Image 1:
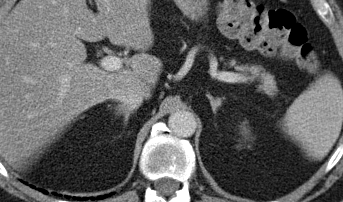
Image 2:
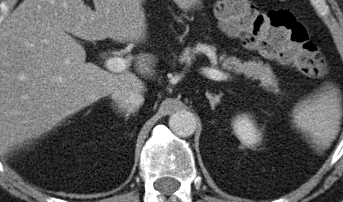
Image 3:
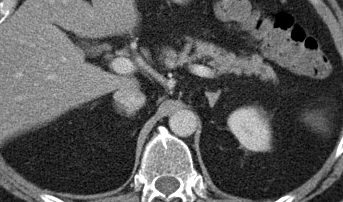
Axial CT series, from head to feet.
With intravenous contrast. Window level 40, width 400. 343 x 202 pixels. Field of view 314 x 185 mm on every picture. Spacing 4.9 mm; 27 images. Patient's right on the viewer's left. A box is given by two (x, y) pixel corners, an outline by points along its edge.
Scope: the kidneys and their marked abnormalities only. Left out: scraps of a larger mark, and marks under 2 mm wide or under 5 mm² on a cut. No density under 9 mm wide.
The left kidney comes into view on image 2. No abnormality is marked on images 1 to 3.
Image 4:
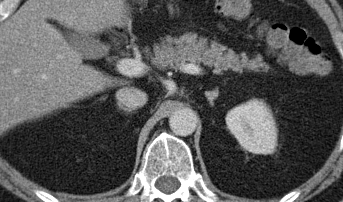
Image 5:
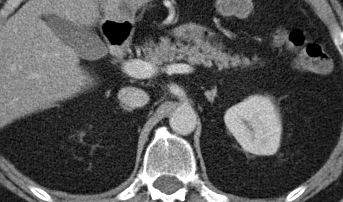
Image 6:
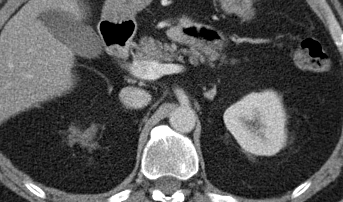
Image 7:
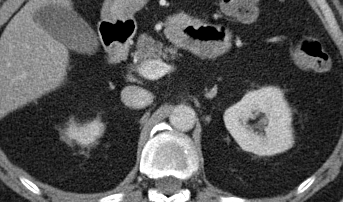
The right kidney comes into view on image 7. Image 5: left kidney (223, 93)-(283, 158). No abnormality is marked on images 4 to 7.
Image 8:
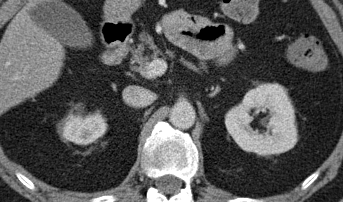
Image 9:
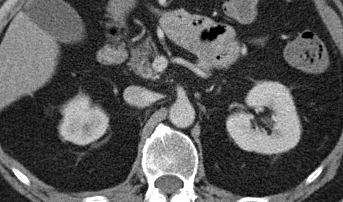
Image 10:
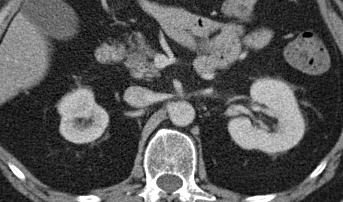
On image 8, right kidney (60, 112)-(109, 147) and left kidney (223, 81)-(300, 157). No abnormality is marked on images 8 to 10.
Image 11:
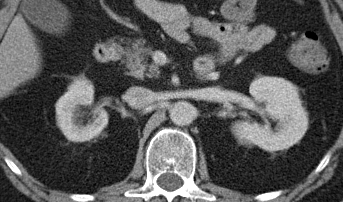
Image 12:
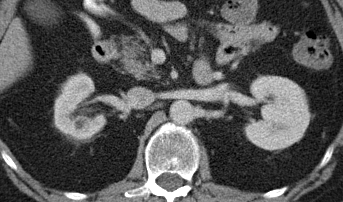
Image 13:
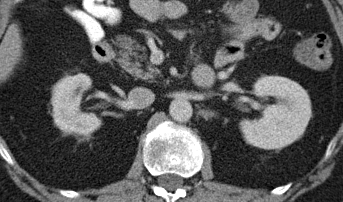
On image 11, right kidney (54, 78)-(110, 144) and left kidney (230, 74)-(311, 154). Images 11 to 13: no abnormality recorded.
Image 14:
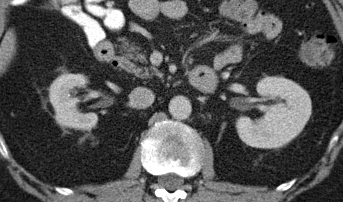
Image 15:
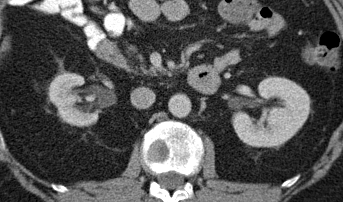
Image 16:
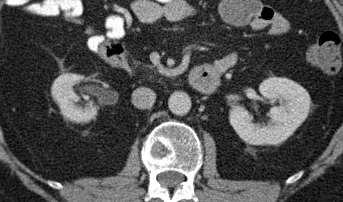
Image 15: right kidney (47, 72)-(100, 129) and left kidney (230, 75)-(312, 150). No abnormality is marked on images 14 to 16.
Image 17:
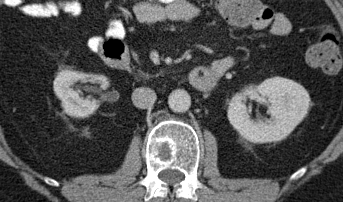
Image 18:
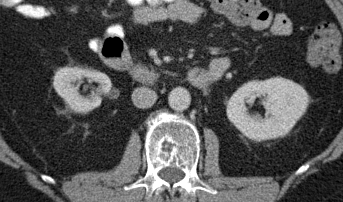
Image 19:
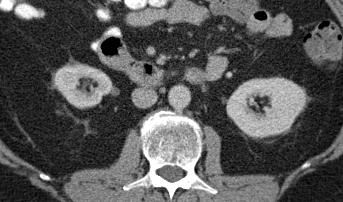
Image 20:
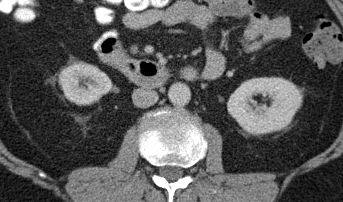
Image 18: right kidney (51, 64)-(114, 115) and left kidney (225, 75)-(310, 144). Images 17 to 20: no abnormality recorded.
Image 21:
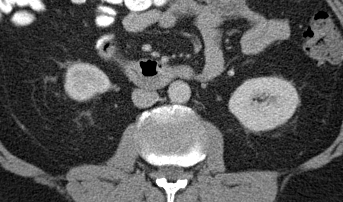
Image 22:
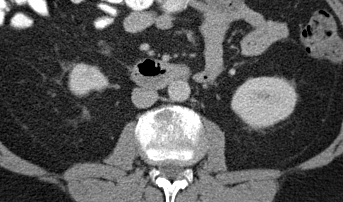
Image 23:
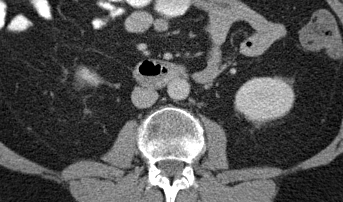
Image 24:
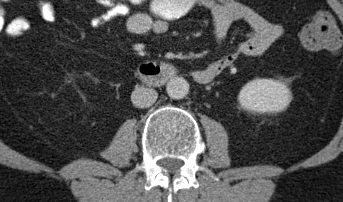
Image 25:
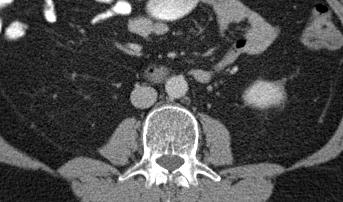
Image 25: left kidney (241, 79)-(287, 110). Images 21 to 25: no abnormality recorded. Right kidney: last seen on image 23.
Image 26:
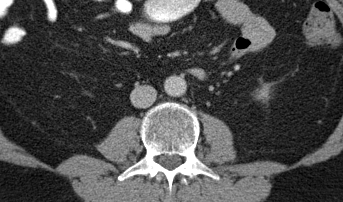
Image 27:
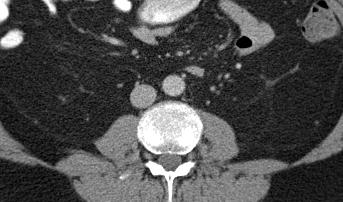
On image 26, left kidney (252, 83)-(272, 102). Images 26 to 27: no abnormality recorded. Left kidney: last seen on image 26.
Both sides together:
The right kidney measures about 10.5 cm from pole to pole (tissue volume about 100 mL), with no marked abnormalities.
The left kidney measures about 13.5 cm from pole to pole (tissue volume about 280 mL), with no marked abnormalities.